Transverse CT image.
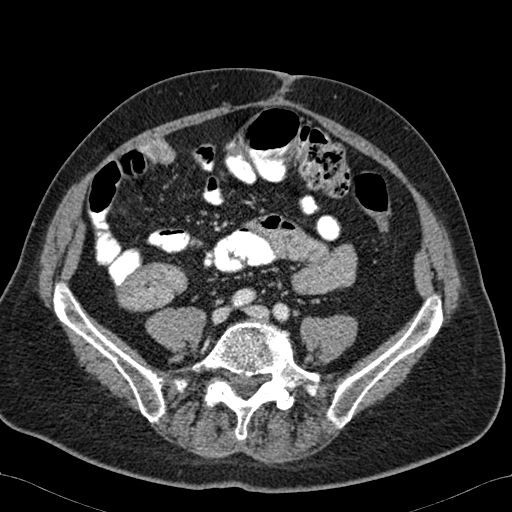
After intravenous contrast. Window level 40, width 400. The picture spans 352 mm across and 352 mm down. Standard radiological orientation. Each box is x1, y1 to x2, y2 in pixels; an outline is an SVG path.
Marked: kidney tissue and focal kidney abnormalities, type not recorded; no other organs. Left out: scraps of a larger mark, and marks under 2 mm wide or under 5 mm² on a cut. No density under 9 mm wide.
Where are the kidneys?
This slice is about 4 cm below the level of the kidney and shows no kidney.
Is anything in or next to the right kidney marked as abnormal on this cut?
No.
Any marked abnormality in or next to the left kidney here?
No.